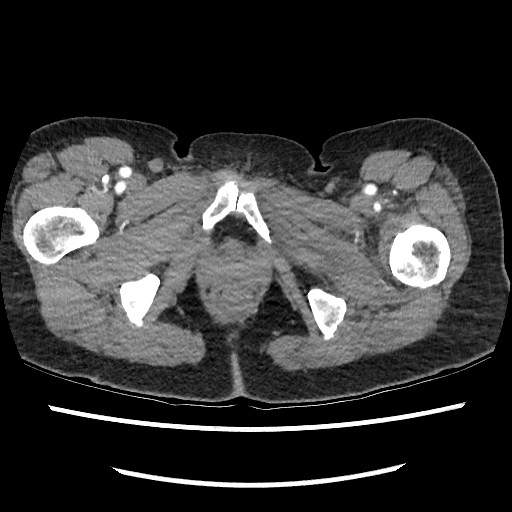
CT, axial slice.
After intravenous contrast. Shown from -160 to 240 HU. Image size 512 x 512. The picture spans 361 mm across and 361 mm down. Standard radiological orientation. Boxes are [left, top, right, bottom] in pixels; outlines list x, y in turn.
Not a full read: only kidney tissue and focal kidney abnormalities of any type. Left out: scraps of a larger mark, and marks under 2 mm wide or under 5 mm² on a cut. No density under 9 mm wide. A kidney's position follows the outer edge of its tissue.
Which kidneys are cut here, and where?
This slice is about 18 cm below the level of the kidneys and shows no kidney.
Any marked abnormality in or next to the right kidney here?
No.
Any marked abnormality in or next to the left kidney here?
No.